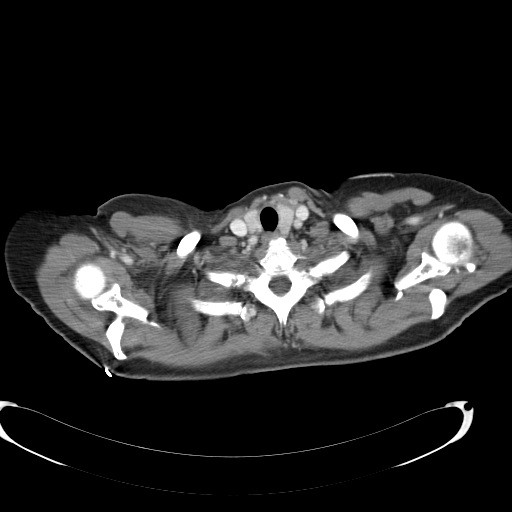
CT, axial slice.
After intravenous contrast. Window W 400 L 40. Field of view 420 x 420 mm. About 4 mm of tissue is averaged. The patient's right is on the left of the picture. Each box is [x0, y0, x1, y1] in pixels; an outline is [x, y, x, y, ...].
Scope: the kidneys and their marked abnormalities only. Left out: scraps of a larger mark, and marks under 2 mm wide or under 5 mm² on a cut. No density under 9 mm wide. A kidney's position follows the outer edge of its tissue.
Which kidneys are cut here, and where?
The slice lies above the level of the kidneys, by roughly 25 cm; no kidney tissue is cut.
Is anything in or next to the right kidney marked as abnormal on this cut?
No.
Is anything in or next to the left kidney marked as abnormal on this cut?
No.